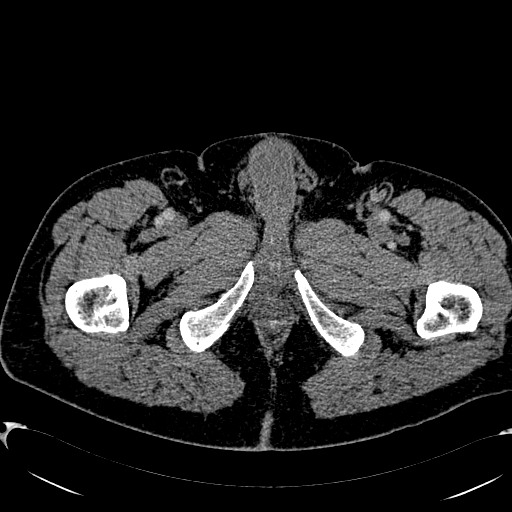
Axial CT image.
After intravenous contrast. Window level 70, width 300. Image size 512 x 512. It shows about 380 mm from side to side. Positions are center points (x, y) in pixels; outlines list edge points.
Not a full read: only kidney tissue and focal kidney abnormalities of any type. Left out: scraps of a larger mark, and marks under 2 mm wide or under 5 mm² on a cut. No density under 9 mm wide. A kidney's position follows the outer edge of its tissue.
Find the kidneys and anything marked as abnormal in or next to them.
This slice is roughly 24 cm below the level of the kidney and shows no kidney.